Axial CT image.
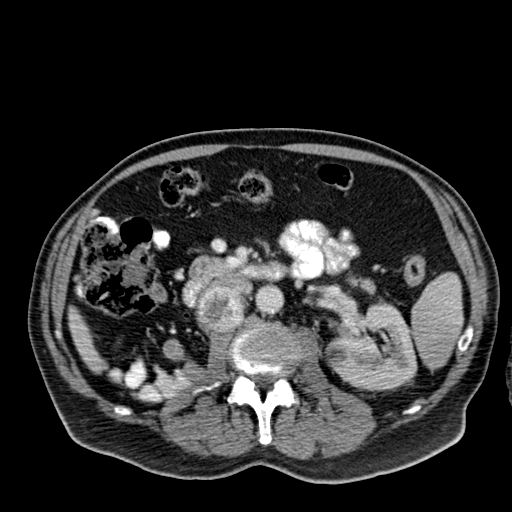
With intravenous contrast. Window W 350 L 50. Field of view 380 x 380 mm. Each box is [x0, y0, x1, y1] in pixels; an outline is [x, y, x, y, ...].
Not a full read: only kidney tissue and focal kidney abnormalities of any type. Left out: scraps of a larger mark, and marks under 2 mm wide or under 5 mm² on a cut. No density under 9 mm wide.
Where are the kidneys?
Right kidney tissue: outline [215, 286, 227, 286, 235, 289, 239, 293, 243, 301, 243, 315, 240, 322, 234, 329, 226, 333, 209, 333, 204, 330, 199, 325, 196, 313, 196, 306, 201, 296, 210, 288], as outlined; it is close to the midline and possibly not kidney. Left kidney tissue: outline [376, 304, 390, 305, 402, 315, 407, 324, 415, 351, 417, 362, 415, 377, 410, 382, 394, 390, 369, 390, 357, 388, 345, 381, 330, 366, 338, 362, 343, 355, 342, 349, 339, 346, 326, 346, 328, 342, 335, 339, 348, 339, 360, 342, 368, 347, 372, 347, 383, 358, 388, 358, 393, 356, 393, 340, 388, 332, 383, 329, 377, 331, 371, 330, 367, 326, 366, 314, 369, 308, 372, 305], cut through its middle third.
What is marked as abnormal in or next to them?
- The left kidney has a lesion of 15 x 15 mm, medial part, at [323, 344, 344, 366]; average density 10 HU, darker than the nearby kidney tissue (about 95 HU).
No lesion is recorded in the right kidney on this cut.